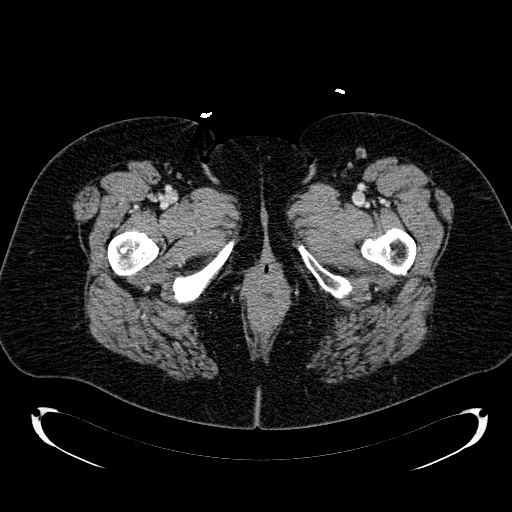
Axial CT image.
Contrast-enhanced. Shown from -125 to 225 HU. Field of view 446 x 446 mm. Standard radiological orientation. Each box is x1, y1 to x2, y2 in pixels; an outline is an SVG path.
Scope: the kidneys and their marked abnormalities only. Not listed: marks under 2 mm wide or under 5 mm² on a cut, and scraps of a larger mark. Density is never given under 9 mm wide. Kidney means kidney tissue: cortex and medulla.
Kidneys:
No kidney is on this slice, which lies roughly 21 cm below the level of the kidneys.